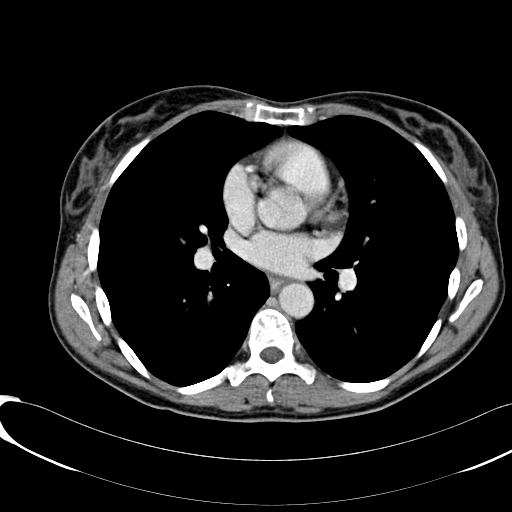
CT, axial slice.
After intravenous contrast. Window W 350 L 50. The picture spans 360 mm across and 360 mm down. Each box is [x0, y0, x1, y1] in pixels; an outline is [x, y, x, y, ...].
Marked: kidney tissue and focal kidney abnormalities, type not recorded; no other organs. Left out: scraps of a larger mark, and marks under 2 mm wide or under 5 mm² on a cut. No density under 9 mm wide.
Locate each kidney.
No kidney is on this slice, which lies roughly 10 cm above the level of the kidneys.
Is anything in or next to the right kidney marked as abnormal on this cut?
No.
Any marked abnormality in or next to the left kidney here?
No.